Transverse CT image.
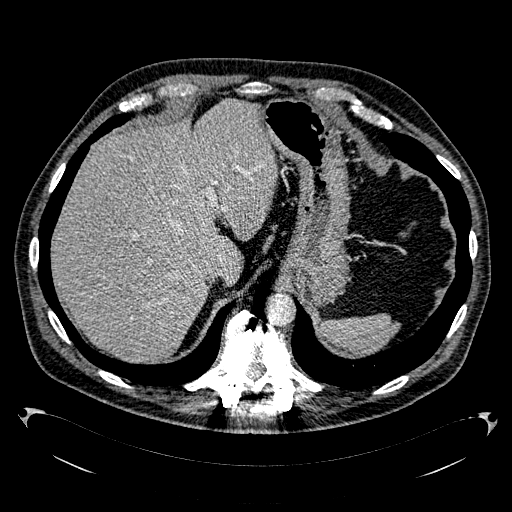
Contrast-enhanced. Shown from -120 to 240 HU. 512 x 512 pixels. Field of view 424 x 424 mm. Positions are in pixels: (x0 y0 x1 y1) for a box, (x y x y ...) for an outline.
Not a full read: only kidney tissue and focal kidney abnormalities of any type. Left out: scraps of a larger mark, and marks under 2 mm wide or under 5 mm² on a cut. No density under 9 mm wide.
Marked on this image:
This slice is roughly 3 cm above the level of the kidney and shows no kidney.